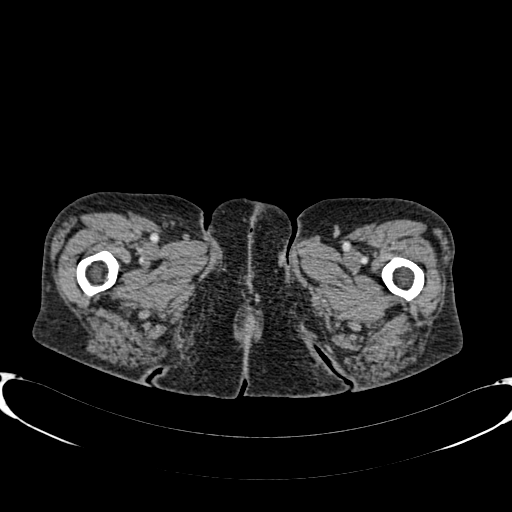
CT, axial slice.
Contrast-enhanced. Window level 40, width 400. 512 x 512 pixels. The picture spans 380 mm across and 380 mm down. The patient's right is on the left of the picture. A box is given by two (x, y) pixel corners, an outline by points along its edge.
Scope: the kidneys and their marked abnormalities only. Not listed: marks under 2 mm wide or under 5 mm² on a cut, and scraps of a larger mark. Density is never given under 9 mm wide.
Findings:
This slice is about 21 cm below the level of the kidney and shows no kidney.